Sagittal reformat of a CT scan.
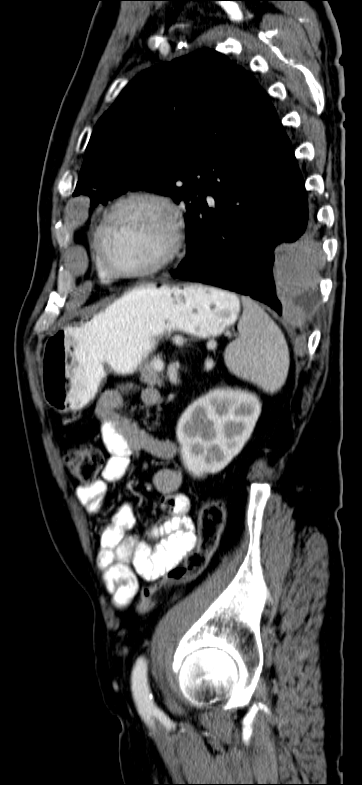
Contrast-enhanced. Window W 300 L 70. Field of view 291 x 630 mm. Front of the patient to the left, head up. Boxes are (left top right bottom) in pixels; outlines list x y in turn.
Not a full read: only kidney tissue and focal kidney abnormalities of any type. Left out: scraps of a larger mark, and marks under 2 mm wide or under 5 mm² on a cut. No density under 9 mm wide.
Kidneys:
Left kidney (174 385 263 480).
The left kidney shows no marked focal lesion here.